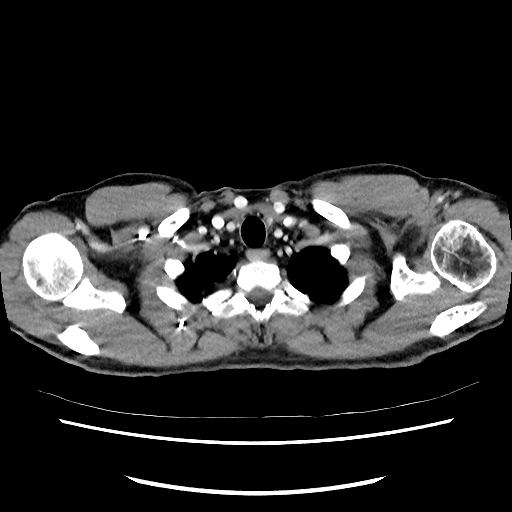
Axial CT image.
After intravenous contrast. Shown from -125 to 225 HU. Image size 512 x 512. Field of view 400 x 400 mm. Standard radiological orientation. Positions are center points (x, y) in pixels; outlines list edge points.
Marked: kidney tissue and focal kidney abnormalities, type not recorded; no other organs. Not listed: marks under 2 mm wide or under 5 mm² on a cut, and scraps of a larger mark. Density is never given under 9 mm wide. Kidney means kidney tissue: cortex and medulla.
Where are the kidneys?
This slice is roughly 28 cm above the level of the kidneys and shows no kidney.
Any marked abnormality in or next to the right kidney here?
No.
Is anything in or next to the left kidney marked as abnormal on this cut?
No.